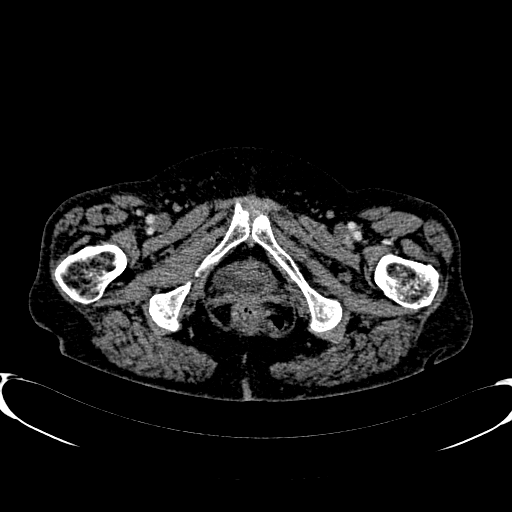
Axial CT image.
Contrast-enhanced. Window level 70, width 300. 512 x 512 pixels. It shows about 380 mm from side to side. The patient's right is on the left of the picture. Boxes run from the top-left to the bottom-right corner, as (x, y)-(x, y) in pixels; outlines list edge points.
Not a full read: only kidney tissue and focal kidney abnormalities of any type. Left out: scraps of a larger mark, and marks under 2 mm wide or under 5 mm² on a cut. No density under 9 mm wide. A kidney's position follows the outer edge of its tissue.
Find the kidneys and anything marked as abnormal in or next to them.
This slice is roughly 17 cm below the level of the kidney and shows no kidney.